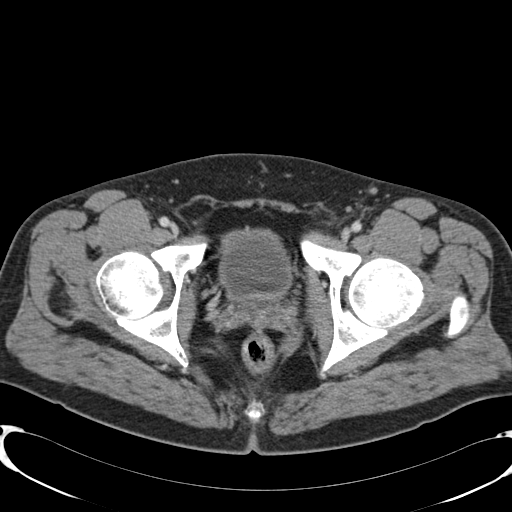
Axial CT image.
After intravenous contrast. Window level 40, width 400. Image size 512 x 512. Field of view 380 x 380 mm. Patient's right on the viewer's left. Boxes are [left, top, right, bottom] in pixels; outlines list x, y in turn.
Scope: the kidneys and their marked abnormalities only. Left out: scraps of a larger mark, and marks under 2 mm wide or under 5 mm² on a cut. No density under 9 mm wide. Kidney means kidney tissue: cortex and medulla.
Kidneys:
No kidney is on this slice, which lies about 22 cm below the level of the kidneys.